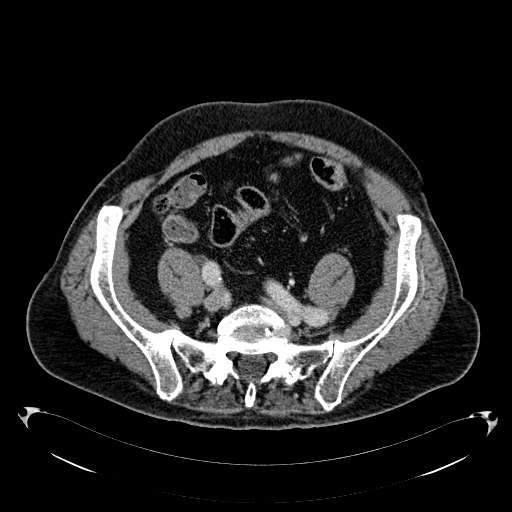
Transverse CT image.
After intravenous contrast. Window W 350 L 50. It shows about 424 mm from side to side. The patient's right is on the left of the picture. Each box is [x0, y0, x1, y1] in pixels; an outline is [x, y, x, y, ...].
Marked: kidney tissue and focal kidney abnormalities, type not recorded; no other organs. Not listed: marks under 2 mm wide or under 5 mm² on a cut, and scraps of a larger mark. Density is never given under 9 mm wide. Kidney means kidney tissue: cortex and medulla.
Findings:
The slice lies below the level of the kidney, by roughly 7 cm; no kidney tissue is cut.